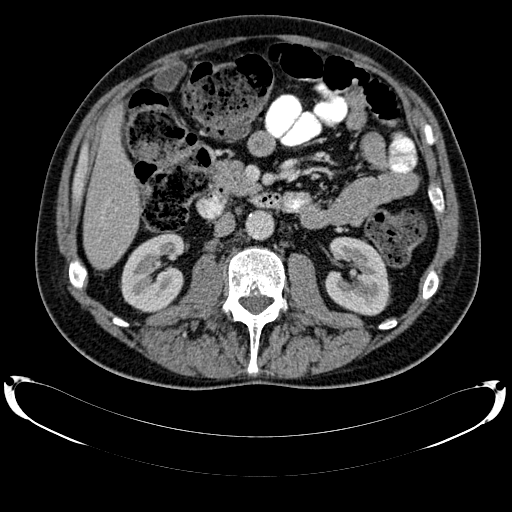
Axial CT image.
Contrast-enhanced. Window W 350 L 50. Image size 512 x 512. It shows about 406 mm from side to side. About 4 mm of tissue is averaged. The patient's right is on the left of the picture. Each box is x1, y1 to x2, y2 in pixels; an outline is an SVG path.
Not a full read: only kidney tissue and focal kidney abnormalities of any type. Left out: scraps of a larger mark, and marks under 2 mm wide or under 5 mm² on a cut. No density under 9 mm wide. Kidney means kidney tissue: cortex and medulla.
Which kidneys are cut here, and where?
Right kidney x1=120 y1=231 x2=187 y2=314. The left renal parenchyma is at x1=323 y1=235 x2=391 y2=318; the slice crosses its mid portion.
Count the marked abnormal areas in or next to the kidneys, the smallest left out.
None.
No abnormality is recorded in either kidney on this cut.